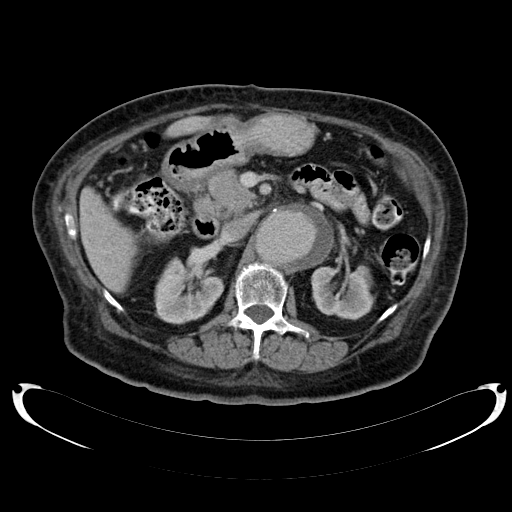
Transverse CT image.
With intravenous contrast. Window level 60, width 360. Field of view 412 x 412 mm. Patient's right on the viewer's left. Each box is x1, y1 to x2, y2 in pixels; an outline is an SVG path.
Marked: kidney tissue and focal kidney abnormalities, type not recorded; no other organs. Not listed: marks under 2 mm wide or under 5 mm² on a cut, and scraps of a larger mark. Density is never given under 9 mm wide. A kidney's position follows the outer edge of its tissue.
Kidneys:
Right kidney x1=153 y1=256 x2=225 y2=326. The left renal parenchyma is at x1=310 y1=264 x2=376 y2=321.
Right renal focal lesion, at x1=174 y1=270 x2=180 y2=275; smaller than 5 mm in this plane.
Right renal focal lesion, at x1=206 y1=307 x2=213 y2=315; only its edge is cut here.